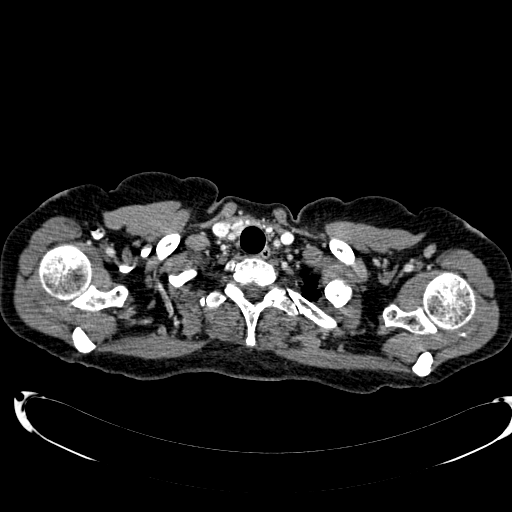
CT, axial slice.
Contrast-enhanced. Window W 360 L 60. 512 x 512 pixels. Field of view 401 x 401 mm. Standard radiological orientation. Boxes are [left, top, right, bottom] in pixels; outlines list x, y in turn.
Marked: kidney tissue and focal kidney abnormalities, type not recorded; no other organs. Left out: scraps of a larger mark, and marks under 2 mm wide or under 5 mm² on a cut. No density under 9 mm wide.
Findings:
No kidney is on this slice, which lies about 27 cm above the level of the kidneys.